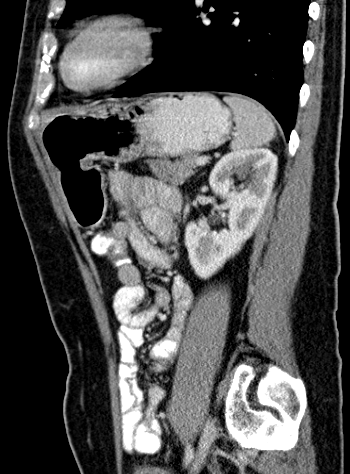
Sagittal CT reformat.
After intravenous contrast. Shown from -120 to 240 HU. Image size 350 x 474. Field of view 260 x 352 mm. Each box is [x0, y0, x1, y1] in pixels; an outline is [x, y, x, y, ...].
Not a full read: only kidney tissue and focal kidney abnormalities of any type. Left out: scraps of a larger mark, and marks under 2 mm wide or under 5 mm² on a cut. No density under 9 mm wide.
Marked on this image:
Left kidney tissue: [183, 146, 279, 279].
No focal abnormality is marked in the left kidney on this image.